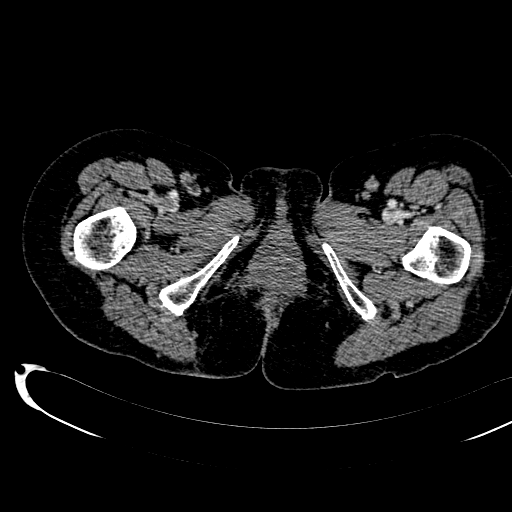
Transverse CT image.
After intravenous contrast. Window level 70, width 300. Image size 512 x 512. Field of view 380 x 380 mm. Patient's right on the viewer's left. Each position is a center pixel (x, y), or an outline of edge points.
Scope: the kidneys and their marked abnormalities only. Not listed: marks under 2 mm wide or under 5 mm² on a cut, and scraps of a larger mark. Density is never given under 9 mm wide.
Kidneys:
No kidney is on this slice, which lies about 26 cm below the level of the kidneys.